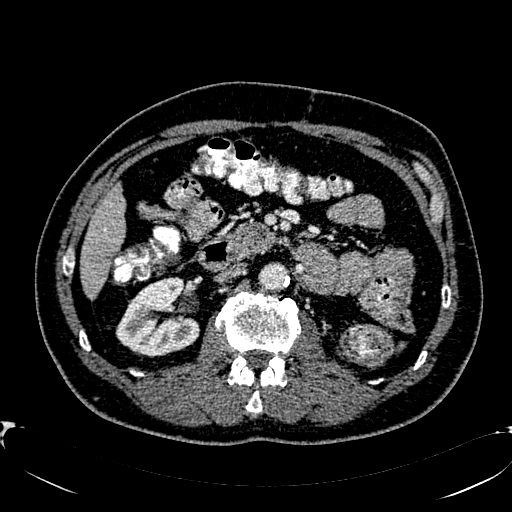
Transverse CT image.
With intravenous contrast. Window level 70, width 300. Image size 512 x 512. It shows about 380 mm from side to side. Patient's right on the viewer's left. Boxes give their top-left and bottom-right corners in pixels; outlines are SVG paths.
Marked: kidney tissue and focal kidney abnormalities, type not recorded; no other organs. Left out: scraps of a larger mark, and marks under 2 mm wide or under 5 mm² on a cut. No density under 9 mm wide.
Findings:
Right kidney tissue: outline M168 278L181 279L184 285L183 290L170 306L158 309L154 312L151 315L152 318L154 319L157 325H161L166 322L176 323L180 322V320H194L198 324L199 335L191 344L179 350L160 356H145V354L133 350L129 346L125 345L120 339H117V328L118 325H120V322L122 321L123 315L125 317L132 302L143 289L156 282Z, cut through its mid portion. The left kidney is absent.
No focal abnormality is marked in the right kidney on this image.